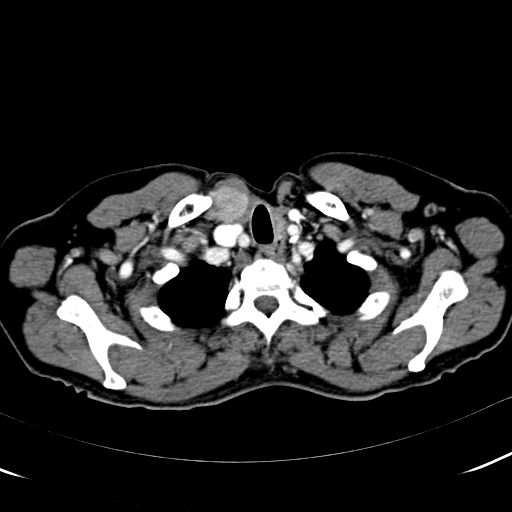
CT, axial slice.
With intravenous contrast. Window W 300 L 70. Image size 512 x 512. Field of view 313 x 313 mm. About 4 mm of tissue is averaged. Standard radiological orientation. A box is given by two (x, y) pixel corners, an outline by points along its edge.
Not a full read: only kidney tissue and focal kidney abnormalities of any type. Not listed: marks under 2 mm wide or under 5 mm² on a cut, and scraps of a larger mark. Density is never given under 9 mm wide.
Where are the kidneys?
This slice is roughly 22 cm above the level of the kidneys and shows no kidney.
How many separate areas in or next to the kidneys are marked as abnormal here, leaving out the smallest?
None.